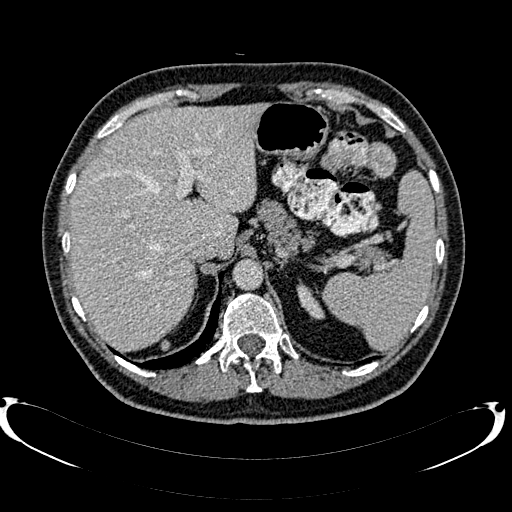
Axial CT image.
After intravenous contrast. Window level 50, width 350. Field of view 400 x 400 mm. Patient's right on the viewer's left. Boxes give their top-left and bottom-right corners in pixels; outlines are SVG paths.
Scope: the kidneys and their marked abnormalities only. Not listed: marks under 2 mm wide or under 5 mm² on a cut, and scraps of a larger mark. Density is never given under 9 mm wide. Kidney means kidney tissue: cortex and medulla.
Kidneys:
The right kidney is not seen on this cut. The left renal parenchyma is at x1=296 y1=282 x2=326 y2=322, cut through its upper pole.
No focal abnormality is marked in the left kidney on this image.